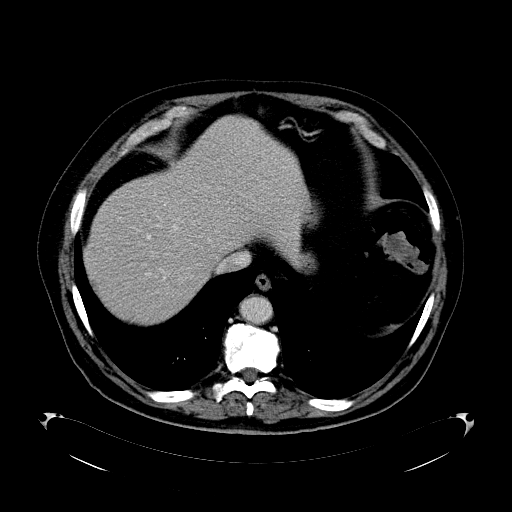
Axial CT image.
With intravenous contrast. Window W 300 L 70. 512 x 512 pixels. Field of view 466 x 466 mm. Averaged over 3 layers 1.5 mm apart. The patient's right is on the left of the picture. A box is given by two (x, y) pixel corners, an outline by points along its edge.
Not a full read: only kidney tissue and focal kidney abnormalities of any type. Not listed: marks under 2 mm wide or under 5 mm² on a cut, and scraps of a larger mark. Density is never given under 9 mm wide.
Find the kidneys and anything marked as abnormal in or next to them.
The slice lies above the level of the kidneys, by about 9 cm; no kidney tissue is cut.